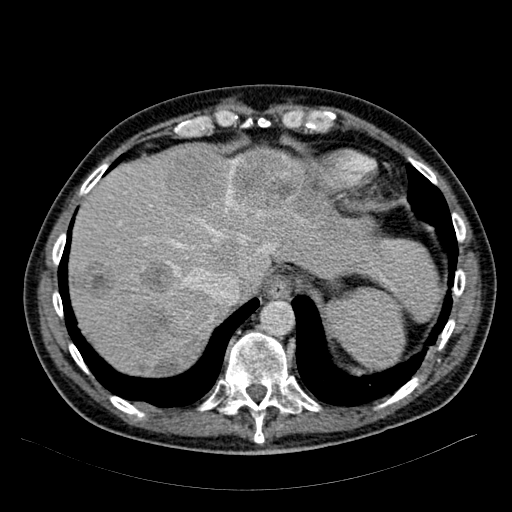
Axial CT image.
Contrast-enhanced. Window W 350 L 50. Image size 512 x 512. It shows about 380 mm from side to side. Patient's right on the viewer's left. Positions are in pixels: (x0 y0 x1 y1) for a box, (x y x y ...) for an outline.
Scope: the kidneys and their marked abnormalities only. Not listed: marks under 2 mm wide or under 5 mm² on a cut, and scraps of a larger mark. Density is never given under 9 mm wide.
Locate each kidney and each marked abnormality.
This slice is about 4 cm above the level of the kidneys and shows no kidney.